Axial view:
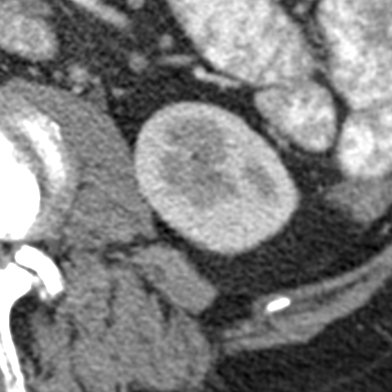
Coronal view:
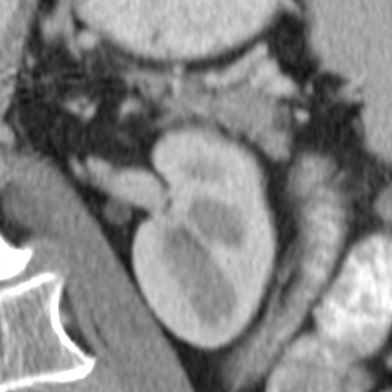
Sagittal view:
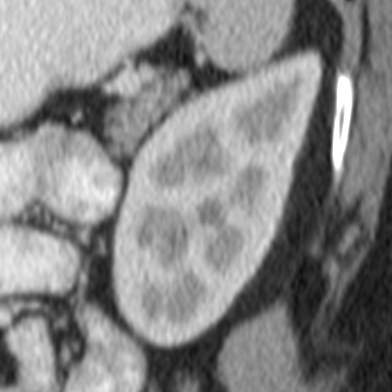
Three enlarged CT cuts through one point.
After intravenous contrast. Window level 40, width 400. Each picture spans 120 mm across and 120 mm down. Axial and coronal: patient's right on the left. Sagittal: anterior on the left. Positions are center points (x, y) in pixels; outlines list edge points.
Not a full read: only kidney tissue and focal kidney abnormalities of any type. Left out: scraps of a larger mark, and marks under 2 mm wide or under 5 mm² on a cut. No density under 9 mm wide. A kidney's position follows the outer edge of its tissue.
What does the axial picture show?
Left kidney tissue: outline (178, 102) (219, 104) (223, 108) (237, 113) (243, 123) (274, 152) (274, 156) (285, 170) (292, 186) (292, 195) (294, 197) (294, 208) (290, 219) (281, 228) (278, 228) (273, 233) (269, 233) (260, 242) (255, 242) (247, 248) (237, 251) (218, 252) (203, 244) (192, 242) (153, 208) (152, 202) (137, 176) (137, 131) (143, 121) (155, 109) (171, 106); the slice crosses its lower third.
No focal abnormality is marked in the left kidney on this image.
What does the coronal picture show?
Left kidney tissue: outline (172, 131) (189, 131) (212, 138) (231, 150) (238, 152) (255, 168) (262, 187) (266, 223) (269, 232) (276, 242) (269, 274) (253, 314) (231, 339) (216, 351) (205, 351) (197, 347) (180, 333) (174, 332) (164, 322) (155, 312) (146, 292) (141, 287) (132, 263) (132, 245) (140, 235) (142, 226) (153, 217) (155, 212) (167, 209) (170, 202) (171, 187) (156, 167) (156, 144).
No focal abnormality is marked in the left kidney on this image.
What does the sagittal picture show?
Left kidney tissue: outline (305, 54) (320, 60) (321, 73) (311, 108) (305, 120) (303, 134) (292, 166) (276, 230) (251, 277) (242, 286) (227, 308) (190, 342) (185, 342) (171, 348) (163, 348) (147, 338) (123, 314) (112, 279) (116, 240) (115, 227) (117, 221) (125, 211) (139, 156) (149, 147) (174, 114) (199, 97) (215, 92) (235, 80) (248, 77) (280, 60).
No abnormality is recorded in the left kidney on this cut.